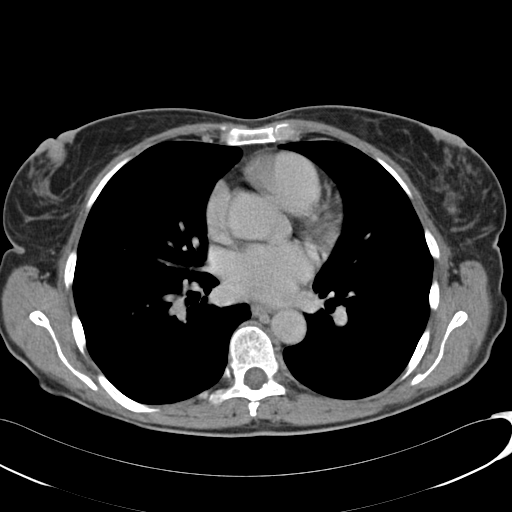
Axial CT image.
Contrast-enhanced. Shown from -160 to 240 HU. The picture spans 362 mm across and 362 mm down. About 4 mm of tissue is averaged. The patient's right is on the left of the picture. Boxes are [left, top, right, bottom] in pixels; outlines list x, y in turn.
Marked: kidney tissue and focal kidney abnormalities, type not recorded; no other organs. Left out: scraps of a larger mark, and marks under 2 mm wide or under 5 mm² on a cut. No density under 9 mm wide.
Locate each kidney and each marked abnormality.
This slice is roughly 9 cm above the level of the kidneys and shows no kidney.